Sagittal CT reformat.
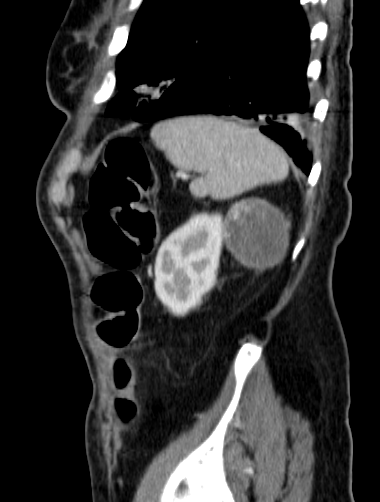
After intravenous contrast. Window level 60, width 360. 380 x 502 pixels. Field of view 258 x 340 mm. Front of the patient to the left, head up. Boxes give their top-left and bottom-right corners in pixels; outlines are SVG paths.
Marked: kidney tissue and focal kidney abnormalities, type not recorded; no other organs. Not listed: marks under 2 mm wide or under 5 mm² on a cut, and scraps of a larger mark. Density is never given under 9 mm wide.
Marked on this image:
Left kidney x1=153 y1=213 x2=227 y2=317.
50 x 44 mm focal lesion of the left kidney, posterior part, outline M250 198H260L270 202L272 206L276 207L284 214V218L289 222V241L286 246L284 256L277 265L270 268L253 269L239 263L235 255L227 248L226 245V240L224 237L225 229L223 227L226 222L225 215L228 213L233 204Z; about 40 HU inside, lower than the kidney tissue beside it (about 165 HU).